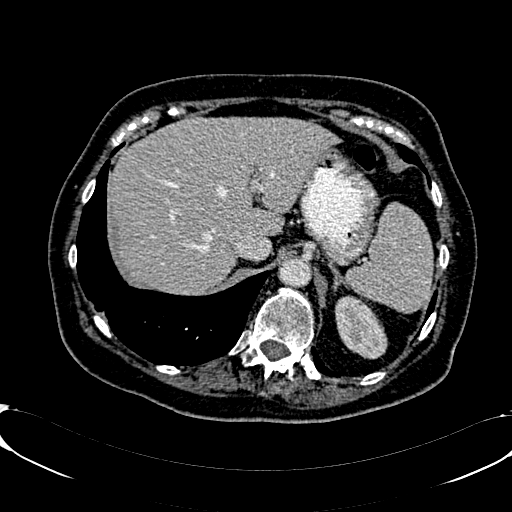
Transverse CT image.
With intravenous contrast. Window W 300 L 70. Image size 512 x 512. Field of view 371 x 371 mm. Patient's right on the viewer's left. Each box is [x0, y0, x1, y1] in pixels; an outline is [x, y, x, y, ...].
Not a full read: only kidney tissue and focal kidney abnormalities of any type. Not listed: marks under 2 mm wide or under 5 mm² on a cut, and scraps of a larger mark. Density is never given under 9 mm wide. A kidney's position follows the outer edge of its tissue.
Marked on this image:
The right kidney is not seen on this cut. Left kidney tissue: outline [346, 296, 355, 296, 360, 299, 370, 309, 381, 326, 387, 338, 387, 348, 379, 358, 364, 359, 367, 358, 357, 355, 345, 344, 341, 338, 335, 314, 335, 306, 340, 299]; the slice crosses its upper third.
The left kidney shows no marked focal abnormality here.